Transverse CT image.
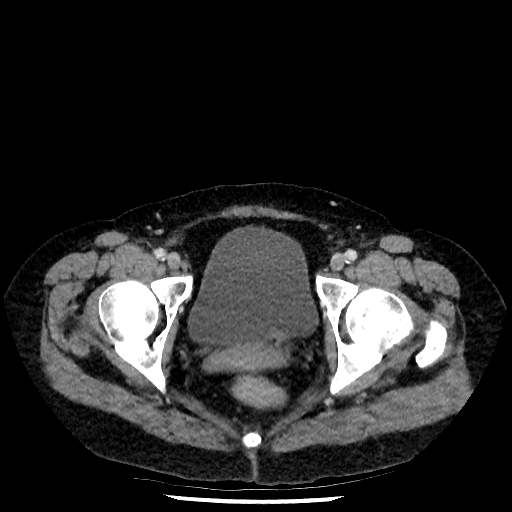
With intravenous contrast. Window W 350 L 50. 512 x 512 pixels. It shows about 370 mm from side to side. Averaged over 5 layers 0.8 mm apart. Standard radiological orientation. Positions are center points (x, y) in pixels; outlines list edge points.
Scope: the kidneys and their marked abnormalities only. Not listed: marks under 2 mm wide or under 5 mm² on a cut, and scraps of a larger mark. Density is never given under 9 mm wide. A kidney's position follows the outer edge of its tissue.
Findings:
This slice is roughly 14 cm below the level of the kidneys and shows no kidney.